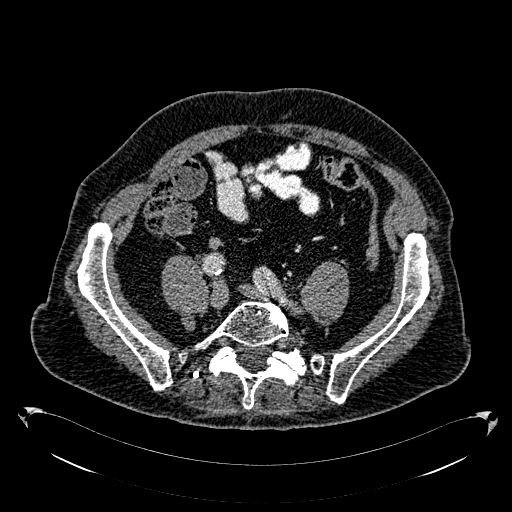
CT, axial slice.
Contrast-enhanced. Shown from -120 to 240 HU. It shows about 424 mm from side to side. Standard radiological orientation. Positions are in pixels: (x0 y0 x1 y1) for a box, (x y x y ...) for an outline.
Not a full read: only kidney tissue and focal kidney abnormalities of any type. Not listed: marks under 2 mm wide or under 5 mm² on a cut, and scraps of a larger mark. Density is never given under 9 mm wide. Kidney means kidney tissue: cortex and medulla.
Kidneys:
The slice lies below the level of the kidney, by roughly 6 cm; no kidney tissue is cut.